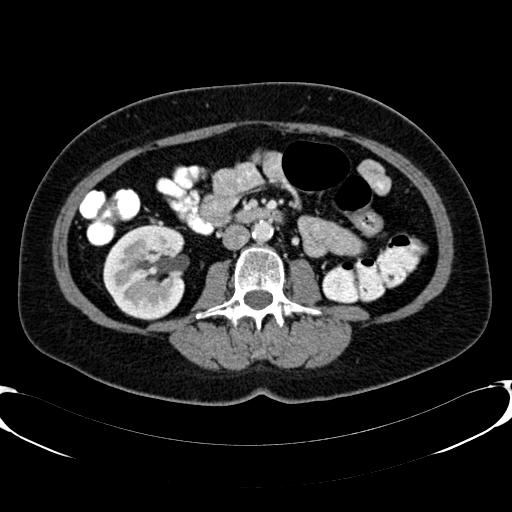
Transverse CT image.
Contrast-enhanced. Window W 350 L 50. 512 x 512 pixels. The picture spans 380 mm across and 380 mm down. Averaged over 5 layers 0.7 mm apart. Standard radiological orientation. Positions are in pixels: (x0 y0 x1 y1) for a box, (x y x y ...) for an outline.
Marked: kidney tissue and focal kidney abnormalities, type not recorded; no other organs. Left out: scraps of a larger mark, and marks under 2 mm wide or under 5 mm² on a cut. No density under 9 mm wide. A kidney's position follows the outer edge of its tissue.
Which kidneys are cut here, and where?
Right kidney tissue: (101 223 187 322). There is no left kidney.
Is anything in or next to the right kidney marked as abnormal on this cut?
No. No focal abnormality is marked in the right kidney on this image.
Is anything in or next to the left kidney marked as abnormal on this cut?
No.